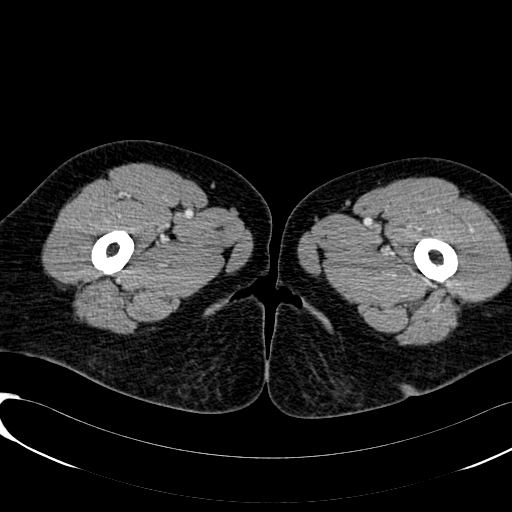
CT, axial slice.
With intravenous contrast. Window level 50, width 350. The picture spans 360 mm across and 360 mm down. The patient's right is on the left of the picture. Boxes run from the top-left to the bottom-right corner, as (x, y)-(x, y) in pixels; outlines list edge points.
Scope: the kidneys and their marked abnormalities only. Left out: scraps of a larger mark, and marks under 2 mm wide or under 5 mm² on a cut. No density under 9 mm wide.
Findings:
The slice lies below the level of the kidneys, by about 27 cm; no kidney tissue is cut.